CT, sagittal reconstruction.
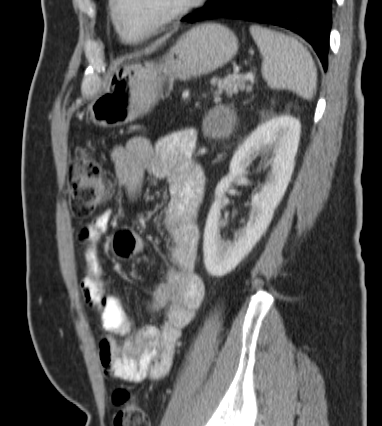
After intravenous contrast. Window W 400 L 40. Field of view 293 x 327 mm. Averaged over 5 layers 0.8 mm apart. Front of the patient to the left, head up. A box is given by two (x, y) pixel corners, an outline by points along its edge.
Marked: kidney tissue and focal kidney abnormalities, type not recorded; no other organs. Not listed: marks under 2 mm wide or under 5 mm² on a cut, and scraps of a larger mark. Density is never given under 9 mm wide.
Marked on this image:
Left kidney (201, 113)-(303, 279).
No focal abnormality is marked in the left kidney on this image.